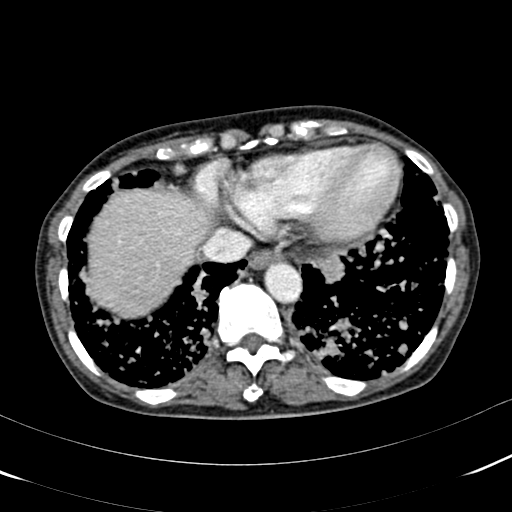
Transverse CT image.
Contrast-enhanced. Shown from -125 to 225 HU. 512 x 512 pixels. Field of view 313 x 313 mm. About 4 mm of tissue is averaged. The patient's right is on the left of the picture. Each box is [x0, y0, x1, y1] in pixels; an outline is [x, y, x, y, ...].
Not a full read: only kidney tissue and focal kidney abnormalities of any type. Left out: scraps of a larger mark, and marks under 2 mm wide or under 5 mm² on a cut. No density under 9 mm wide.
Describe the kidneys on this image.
No kidney is on this slice, which lies about 3 cm above the level of the kidneys.